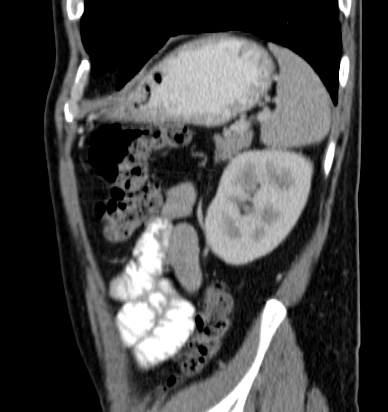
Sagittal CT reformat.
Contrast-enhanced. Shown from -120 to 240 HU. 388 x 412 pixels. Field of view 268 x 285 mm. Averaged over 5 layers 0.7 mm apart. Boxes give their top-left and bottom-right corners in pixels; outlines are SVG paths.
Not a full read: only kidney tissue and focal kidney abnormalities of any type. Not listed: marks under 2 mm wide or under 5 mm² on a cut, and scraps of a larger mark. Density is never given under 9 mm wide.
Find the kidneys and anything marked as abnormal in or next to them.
Left kidney tissue: outline M251 150H283L303 155L311 163L312 166L311 186L306 204L295 226L285 238L270 252L244 264H232L227 262L218 255L209 245L205 233V220L210 204L219 187L223 171L229 164L230 159L235 158L238 155Z.
No focal abnormality is recorded in the left kidney on this cut.